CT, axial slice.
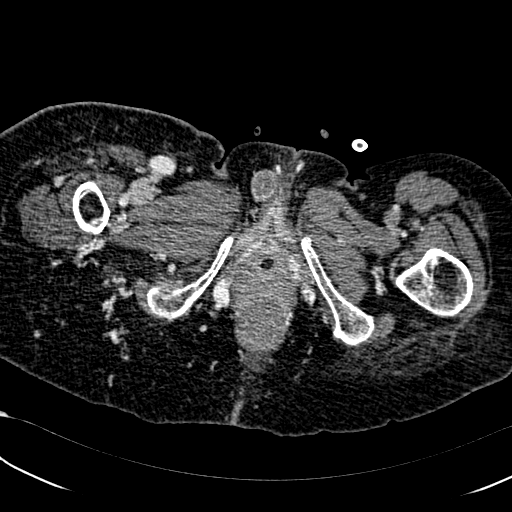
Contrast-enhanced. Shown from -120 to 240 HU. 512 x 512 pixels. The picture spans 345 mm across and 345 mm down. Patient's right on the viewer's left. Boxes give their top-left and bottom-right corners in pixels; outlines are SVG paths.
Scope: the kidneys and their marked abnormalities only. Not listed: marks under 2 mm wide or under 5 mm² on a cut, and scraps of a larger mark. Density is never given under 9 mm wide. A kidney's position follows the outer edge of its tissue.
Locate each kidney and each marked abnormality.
No kidney is on this slice, which lies about 23 cm below the level of the kidney.